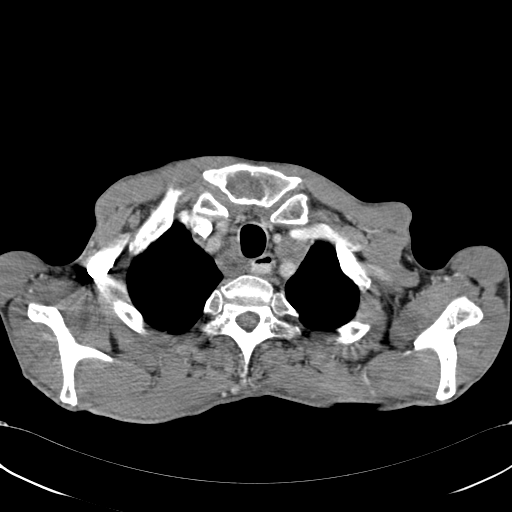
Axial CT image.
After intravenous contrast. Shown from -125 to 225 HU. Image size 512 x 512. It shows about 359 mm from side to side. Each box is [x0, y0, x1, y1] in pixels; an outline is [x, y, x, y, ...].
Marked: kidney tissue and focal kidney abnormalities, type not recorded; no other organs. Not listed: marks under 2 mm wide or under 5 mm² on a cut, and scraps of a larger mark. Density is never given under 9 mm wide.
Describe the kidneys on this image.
This slice is roughly 29 cm above the level of the kidney and shows no kidney.